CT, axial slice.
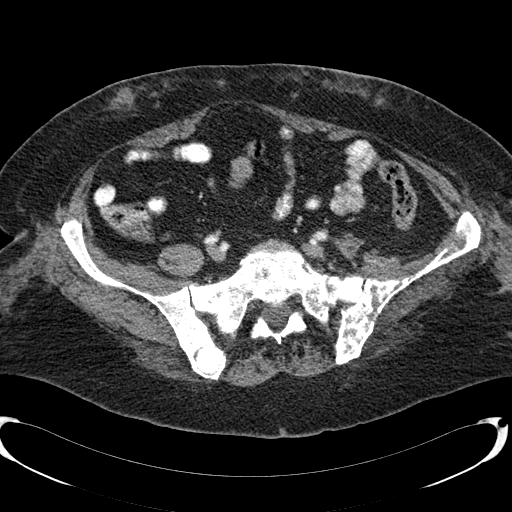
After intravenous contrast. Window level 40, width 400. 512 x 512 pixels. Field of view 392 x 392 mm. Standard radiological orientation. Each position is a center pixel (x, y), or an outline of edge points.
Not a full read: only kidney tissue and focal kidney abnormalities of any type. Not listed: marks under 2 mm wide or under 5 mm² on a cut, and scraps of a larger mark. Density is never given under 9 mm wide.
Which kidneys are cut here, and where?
No kidney is on this slice, which lies roughly 8 cm below the level of the kidneys.
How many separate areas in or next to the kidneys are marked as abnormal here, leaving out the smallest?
None.